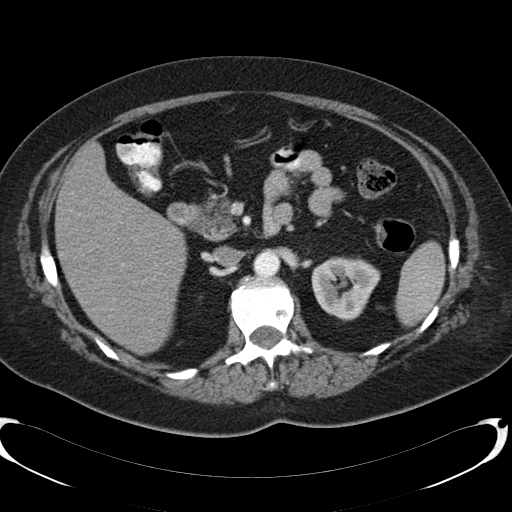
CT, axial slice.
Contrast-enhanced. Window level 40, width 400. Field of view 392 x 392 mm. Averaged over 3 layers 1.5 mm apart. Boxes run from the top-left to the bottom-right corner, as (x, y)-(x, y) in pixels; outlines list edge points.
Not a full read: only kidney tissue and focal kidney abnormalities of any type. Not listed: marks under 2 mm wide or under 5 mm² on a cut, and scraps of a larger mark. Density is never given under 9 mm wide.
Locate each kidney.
The right kidney ends at about this level. Left kidney tissue: outline (331, 258) (351, 258) (355, 260) (363, 260) (376, 267) (380, 272) (380, 280) (378, 284) (370, 295) (363, 312) (356, 319) (343, 320) (328, 314) (321, 307) (314, 293) (312, 285) (312, 272) (318, 265), at the level of its upper third.
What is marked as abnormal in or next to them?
The left kidney shows no marked lesion here.